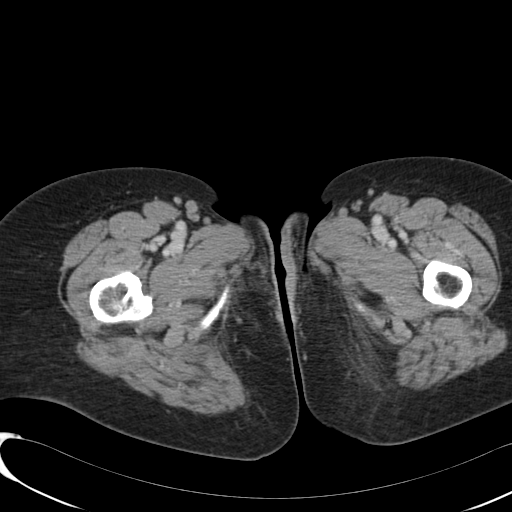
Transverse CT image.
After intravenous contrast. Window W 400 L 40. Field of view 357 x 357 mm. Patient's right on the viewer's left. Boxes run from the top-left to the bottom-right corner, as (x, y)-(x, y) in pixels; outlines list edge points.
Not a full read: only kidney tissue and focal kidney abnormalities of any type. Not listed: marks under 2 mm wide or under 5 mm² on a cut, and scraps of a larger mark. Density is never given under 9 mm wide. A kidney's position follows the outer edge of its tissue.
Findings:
This slice is about 23 cm below the level of the kidneys and shows no kidney.